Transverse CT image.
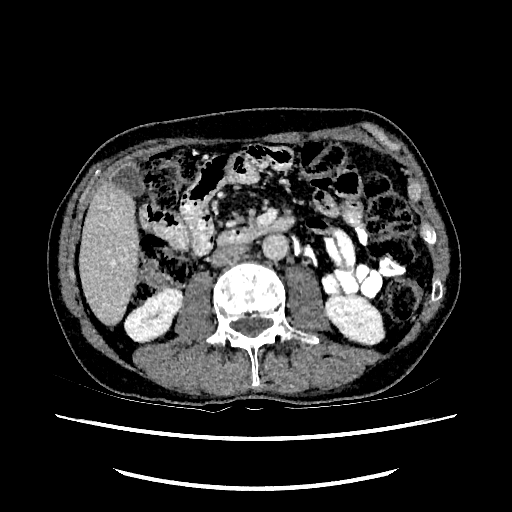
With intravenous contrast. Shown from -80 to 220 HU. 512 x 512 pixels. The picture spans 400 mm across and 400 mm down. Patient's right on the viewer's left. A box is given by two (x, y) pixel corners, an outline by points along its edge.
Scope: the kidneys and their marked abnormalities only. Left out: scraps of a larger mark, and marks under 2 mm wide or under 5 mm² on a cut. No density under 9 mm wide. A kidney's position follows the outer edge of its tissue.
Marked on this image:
Right kidney (123, 289)-(184, 343), at the level of its lower third. The left renal parenchyma is at (325, 294)-(386, 346), cut through its lower third.
No focal abnormality is recorded in either kidney on this cut.